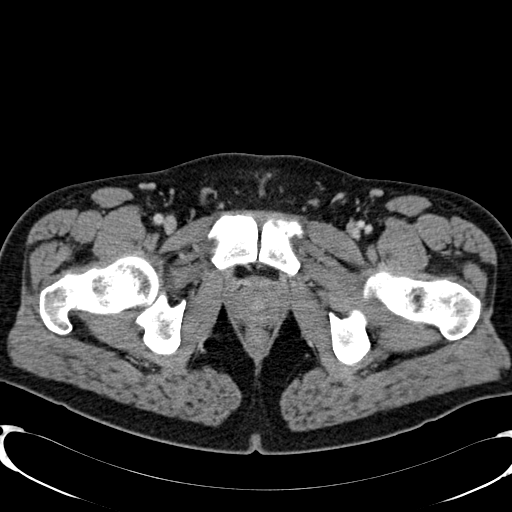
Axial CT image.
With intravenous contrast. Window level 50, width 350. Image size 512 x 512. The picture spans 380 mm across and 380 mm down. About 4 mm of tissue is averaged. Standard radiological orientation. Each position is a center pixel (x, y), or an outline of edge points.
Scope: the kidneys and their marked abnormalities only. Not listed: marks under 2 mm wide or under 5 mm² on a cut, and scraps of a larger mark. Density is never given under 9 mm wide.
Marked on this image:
No kidney is on this slice, which lies about 24 cm below the level of the kidneys.